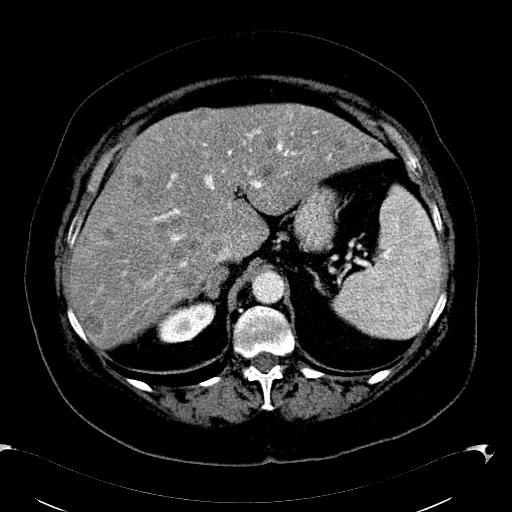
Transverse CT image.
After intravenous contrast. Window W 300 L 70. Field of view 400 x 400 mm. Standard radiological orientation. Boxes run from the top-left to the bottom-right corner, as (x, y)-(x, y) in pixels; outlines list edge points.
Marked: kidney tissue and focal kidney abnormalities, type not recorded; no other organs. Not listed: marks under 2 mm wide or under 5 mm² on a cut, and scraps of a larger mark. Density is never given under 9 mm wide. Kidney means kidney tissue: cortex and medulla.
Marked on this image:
Right kidney tissue: outline (198, 306) (211, 306) (214, 310) (214, 316) (212, 317) (212, 320) (201, 332) (199, 332) (195, 337) (182, 342) (166, 343) (162, 340) (165, 339) (161, 337) (161, 326) (166, 320) (176, 315) (180, 311) (190, 310) (191, 308) (195, 308), cut through its upper third. No left kidney on this image.
No focal abnormality is marked in the right kidney on this image.